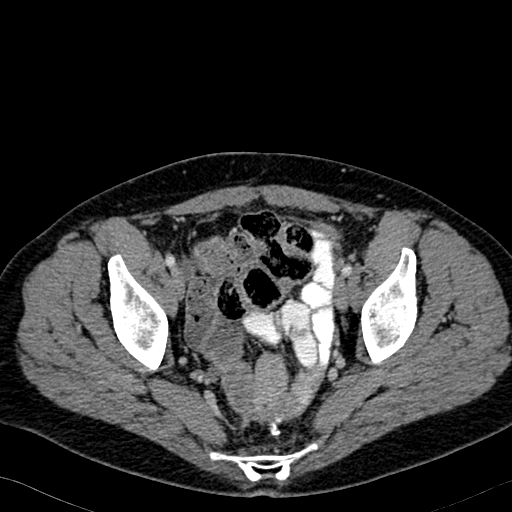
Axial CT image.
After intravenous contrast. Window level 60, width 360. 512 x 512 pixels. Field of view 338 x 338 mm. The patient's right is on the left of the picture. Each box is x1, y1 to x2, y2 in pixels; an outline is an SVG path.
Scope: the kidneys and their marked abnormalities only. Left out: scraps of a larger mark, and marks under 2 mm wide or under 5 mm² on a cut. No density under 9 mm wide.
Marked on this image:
No kidney is on this slice, which lies about 12 cm below the level of the kidneys.